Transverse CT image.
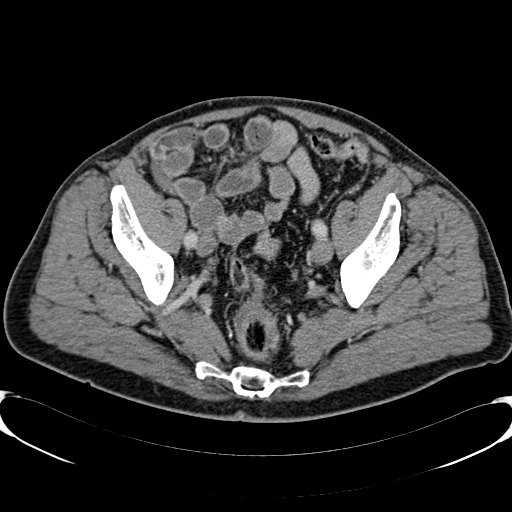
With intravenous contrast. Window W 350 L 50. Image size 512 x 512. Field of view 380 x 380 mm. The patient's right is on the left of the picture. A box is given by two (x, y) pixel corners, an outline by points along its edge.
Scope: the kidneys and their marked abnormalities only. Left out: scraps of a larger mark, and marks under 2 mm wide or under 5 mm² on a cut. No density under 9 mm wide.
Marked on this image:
The slice lies below the level of the kidneys, by about 11 cm; no kidney tissue is cut.